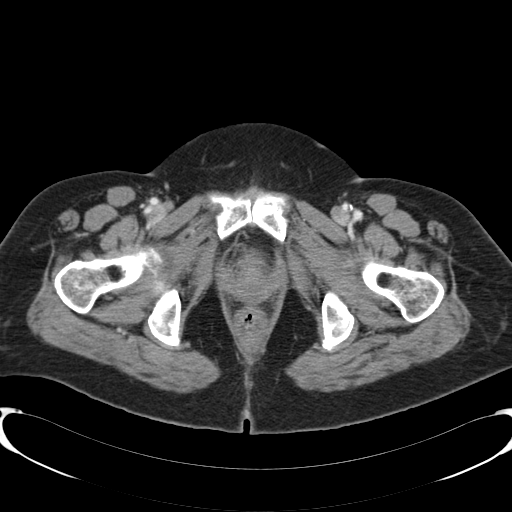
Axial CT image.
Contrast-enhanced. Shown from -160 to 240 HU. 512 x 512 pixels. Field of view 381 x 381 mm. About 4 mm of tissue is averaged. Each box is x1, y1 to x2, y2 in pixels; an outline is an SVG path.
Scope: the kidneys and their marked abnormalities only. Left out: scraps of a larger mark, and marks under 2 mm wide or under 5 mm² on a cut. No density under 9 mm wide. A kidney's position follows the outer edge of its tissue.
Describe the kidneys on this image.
No kidney is on this slice, which lies about 19 cm below the level of the kidneys.